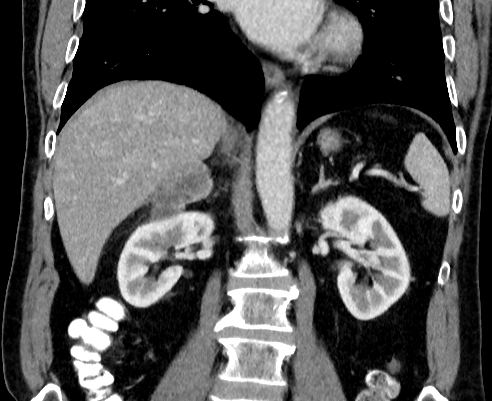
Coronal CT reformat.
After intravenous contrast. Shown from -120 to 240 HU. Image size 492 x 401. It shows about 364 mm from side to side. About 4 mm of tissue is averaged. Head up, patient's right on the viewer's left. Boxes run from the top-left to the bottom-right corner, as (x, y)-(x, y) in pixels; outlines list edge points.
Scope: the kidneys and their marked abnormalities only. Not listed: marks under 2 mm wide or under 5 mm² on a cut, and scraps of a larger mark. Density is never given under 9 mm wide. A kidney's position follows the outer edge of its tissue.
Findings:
Right kidney tissue: outline (190, 212) (202, 213) (211, 220) (211, 235) (204, 242) (196, 243) (182, 249) (161, 250) (157, 261) (150, 263) (148, 265) (145, 276) (149, 279) (156, 279) (165, 269) (169, 267) (180, 266) (180, 278) (169, 293) (154, 305) (147, 308) (138, 308) (131, 306) (123, 298) (120, 292) (118, 279) (118, 265) (120, 257) (128, 239) (139, 226) (150, 221) (156, 221) (159, 219). Left kidney tissue: outline (341, 197) (359, 198) (382, 214) (398, 237) (408, 258) (410, 268) (410, 280) (407, 290) (400, 299) (388, 310) (380, 316) (369, 321) (358, 320) (347, 309) (339, 293) (338, 274) (343, 263) (349, 262) (351, 263) (356, 275) (355, 282) (360, 285) (371, 287) (375, 278) (380, 274) (380, 272) (377, 267) (371, 264) (368, 261) (368, 259) (361, 253) (361, 249) (359, 247) (333, 231) (325, 230) (321, 223) (321, 212) (323, 208) (331, 203) (336, 202).
- 57 x 32 mm mass next to the right kidney, outline (188, 164) (202, 164) (207, 167) (211, 191) (200, 200) (190, 204) (183, 205) (180, 208) (181, 211) (179, 214) (157, 221) (151, 221) (151, 214) (154, 207) (150, 201) (150, 197) (154, 194) (155, 190) (160, 186) (165, 174) (179, 166); probably arising from the adrenal gland; average density 55 HU, hypodense to the adjacent parenchyma (175 HU).